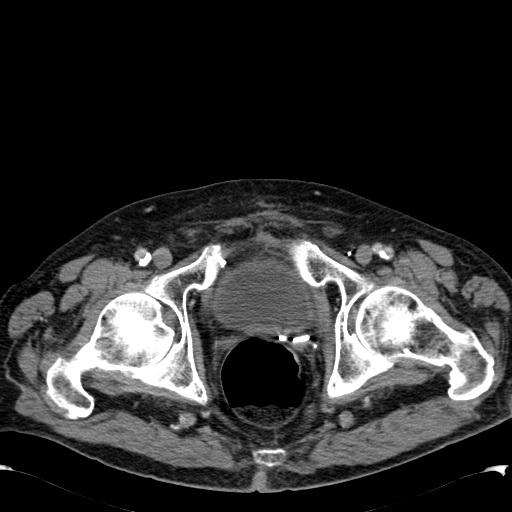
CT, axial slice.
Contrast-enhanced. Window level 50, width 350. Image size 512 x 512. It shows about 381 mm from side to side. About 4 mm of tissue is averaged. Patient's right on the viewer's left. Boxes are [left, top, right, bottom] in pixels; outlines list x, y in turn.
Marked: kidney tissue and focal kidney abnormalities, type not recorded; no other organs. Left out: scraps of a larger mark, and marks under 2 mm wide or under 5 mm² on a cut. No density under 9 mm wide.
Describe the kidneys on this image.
No kidney is on this slice, which lies about 19 cm below the level of the kidneys.